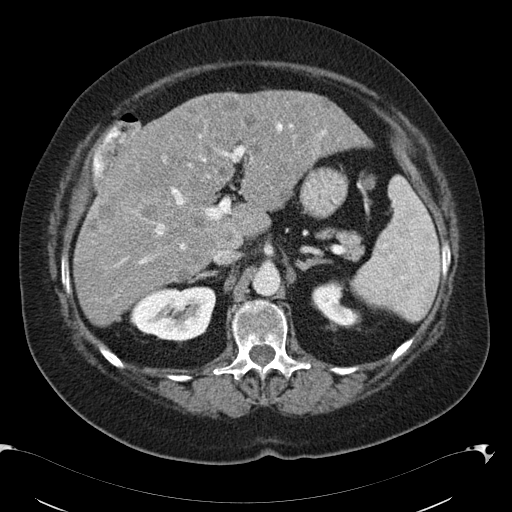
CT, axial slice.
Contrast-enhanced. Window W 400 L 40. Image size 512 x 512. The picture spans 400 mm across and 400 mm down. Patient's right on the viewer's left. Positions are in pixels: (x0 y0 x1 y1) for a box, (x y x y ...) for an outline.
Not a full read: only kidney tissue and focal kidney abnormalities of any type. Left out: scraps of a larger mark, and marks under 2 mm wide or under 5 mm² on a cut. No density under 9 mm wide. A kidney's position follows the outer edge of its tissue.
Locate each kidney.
Right kidney tissue: (131 286 218 342). Left kidney tissue: (312 283 358 327), cut through its upper pole.
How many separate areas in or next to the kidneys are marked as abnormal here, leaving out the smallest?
None.
No abnormality is recorded in either kidney on this cut.